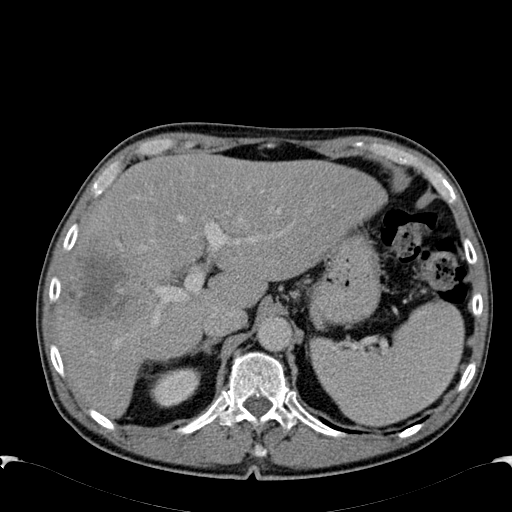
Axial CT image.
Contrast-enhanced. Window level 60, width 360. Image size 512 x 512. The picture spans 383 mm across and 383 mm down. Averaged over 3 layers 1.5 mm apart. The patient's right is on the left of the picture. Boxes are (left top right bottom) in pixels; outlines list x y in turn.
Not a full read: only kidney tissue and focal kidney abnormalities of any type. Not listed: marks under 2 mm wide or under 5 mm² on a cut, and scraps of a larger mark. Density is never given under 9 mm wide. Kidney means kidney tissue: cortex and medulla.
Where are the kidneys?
Right kidney tissue: outline (183 368 192 369 197 372 199 379 197 389 180 404 163 406 156 403 153 397 155 382 161 376); the slice crosses its upper third. No left kidney on this image.
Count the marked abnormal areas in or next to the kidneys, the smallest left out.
None.
No focal abnormality is marked in the right kidney on this image.